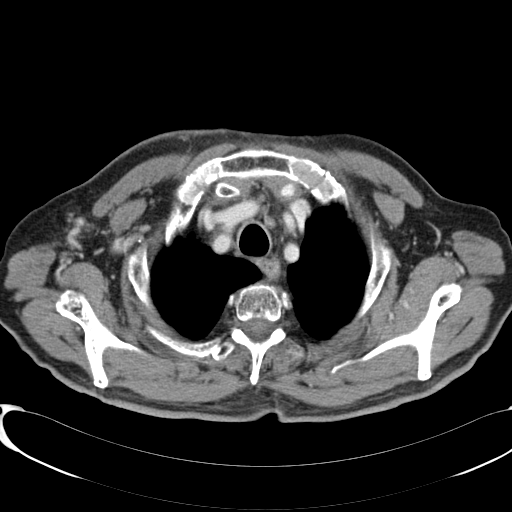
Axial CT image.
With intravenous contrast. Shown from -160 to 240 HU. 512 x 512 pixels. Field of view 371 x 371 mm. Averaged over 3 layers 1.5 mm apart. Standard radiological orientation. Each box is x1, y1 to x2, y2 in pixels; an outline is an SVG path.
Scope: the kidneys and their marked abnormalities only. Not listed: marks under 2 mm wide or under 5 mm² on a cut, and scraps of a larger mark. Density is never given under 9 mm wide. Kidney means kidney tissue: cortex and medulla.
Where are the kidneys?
This slice is roughly 22 cm above the level of the kidneys and shows no kidney.
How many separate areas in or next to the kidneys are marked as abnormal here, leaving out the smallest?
None.